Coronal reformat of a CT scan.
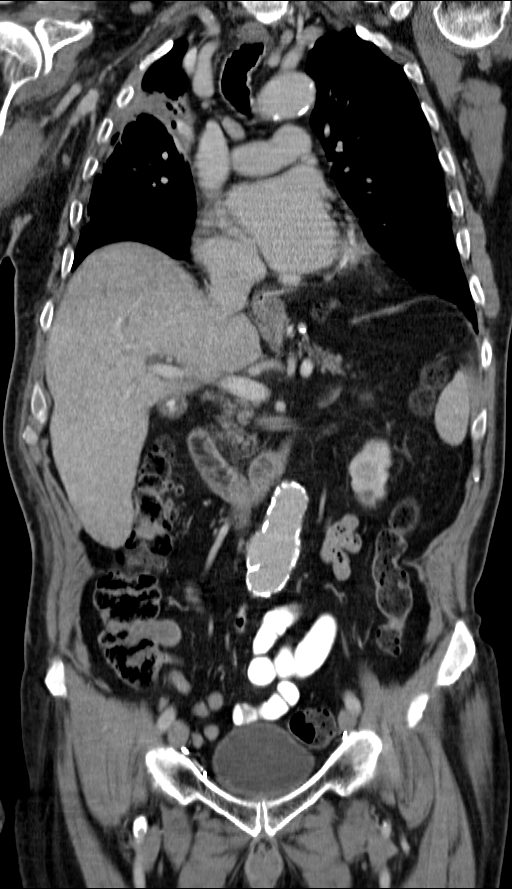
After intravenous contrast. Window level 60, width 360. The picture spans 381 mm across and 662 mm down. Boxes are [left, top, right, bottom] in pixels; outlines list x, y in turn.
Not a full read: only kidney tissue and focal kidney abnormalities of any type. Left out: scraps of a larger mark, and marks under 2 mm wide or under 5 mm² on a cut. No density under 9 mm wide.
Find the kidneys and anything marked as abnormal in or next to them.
The right kidney is not seen on this cut. Left kidney tissue: outline [380, 440, 385, 440, 388, 442, 388, 456, 391, 461, 386, 471, 388, 479, 386, 484, 386, 495, 377, 502, 368, 502, 365, 498, 359, 499, 352, 490, 352, 480, 349, 475, 349, 469, 351, 461, 362, 450, 366, 442].
No focal abnormality is marked in the left kidney on this image.